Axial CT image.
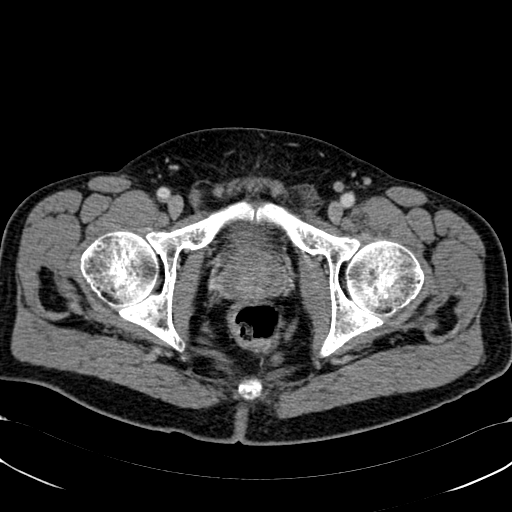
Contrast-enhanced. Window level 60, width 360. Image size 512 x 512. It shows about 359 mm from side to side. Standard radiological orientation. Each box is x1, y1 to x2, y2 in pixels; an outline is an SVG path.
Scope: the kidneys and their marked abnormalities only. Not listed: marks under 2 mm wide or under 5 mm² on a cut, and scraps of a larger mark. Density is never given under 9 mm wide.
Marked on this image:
No kidney is on this slice, which lies roughly 16 cm below the level of the kidneys.